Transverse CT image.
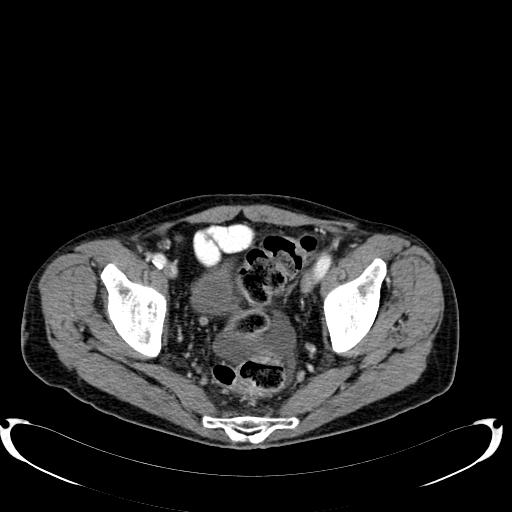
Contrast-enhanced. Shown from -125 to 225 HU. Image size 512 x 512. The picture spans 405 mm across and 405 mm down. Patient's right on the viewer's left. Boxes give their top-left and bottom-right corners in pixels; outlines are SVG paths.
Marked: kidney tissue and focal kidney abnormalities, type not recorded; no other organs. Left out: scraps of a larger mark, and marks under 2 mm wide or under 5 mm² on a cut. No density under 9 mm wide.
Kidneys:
This slice is about 12 cm below the level of the kidney and shows no kidney.